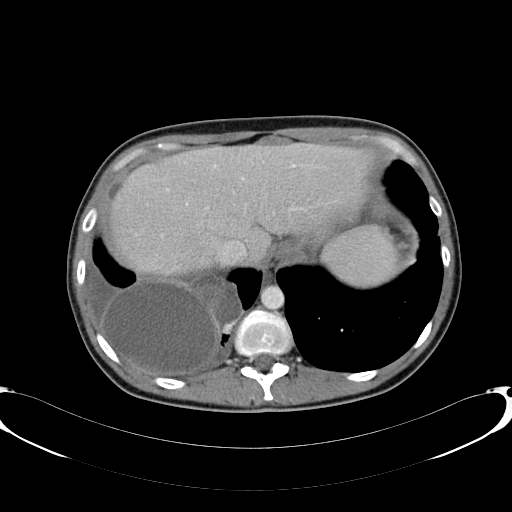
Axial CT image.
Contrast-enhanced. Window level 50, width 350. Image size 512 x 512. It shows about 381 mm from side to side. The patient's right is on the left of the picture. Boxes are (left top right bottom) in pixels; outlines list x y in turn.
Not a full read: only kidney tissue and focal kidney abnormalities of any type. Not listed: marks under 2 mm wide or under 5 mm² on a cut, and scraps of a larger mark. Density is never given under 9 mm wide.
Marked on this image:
The slice lies above the level of the kidneys, by less than 3 cm; no kidney tissue is cut.